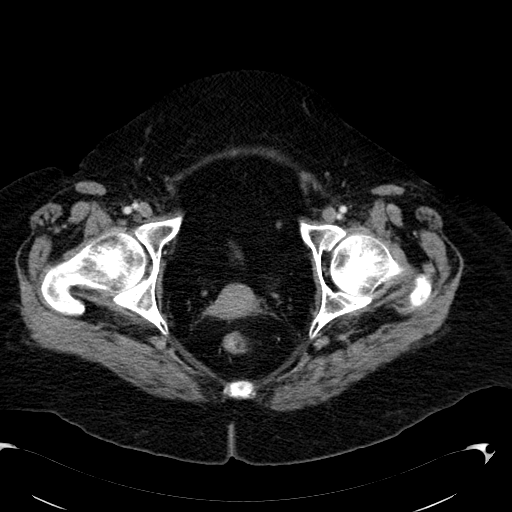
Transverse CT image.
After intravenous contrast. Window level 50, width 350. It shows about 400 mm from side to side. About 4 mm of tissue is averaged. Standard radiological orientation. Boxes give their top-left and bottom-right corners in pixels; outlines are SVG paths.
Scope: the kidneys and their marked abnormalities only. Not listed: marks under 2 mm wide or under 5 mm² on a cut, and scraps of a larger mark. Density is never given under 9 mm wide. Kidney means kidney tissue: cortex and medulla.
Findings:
The slice lies below the level of the kidneys, by about 18 cm; no kidney tissue is cut.